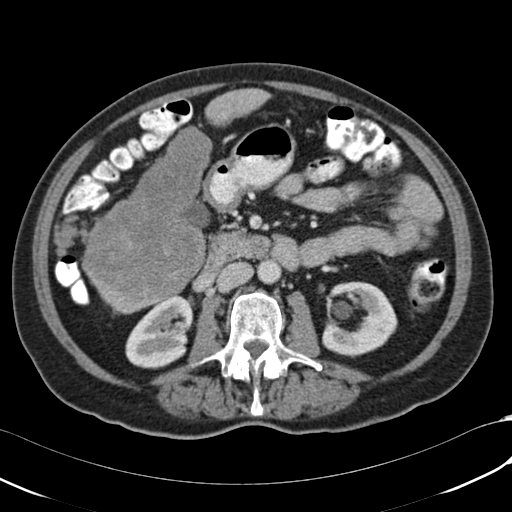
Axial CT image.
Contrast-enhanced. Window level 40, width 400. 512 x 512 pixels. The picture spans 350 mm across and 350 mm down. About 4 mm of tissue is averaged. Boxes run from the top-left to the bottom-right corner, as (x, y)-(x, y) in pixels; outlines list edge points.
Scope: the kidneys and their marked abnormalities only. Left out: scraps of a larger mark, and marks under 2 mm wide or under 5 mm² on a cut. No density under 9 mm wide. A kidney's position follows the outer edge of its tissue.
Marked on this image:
Right kidney tissue: outline (173, 296) (181, 296) (180, 297) (189, 304) (192, 312) (192, 323) (183, 334) (188, 340) (186, 342) (186, 350) (185, 348) (183, 354) (177, 359) (160, 367) (137, 365) (128, 358) (126, 353) (131, 332) (136, 324) (141, 321) (151, 310) (166, 300) (172, 298). Left kidney tissue: outline (347, 282) (366, 283) (379, 289) (384, 294) (388, 303) (394, 310) (396, 319) (398, 321) (397, 327) (391, 334) (391, 337) (386, 342) (382, 343) (373, 350) (365, 352) (363, 354) (346, 354) (337, 352) (328, 348) (323, 342) (325, 329) (329, 324) (334, 324) (338, 328) (342, 328) (345, 331) (351, 331) (354, 330) (361, 323) (363, 317) (369, 312) (363, 307) (360, 306) (360, 298) (355, 294) (339, 293) (334, 295) (331, 292) (335, 285) (345, 284).
No lesion is recorded in either kidney on this cut.